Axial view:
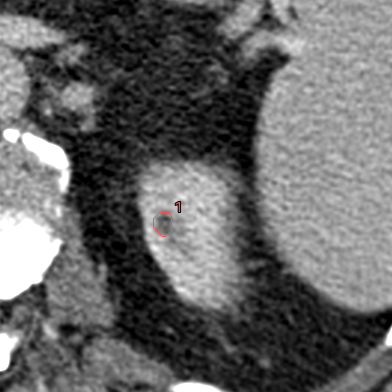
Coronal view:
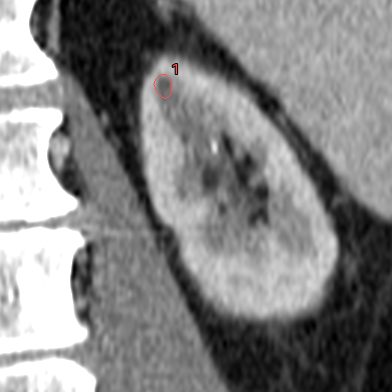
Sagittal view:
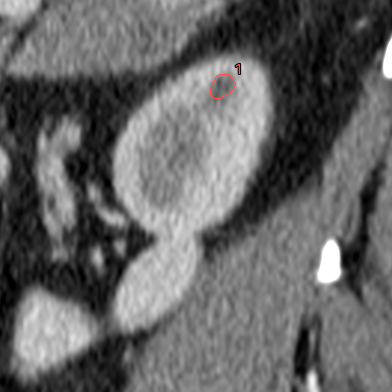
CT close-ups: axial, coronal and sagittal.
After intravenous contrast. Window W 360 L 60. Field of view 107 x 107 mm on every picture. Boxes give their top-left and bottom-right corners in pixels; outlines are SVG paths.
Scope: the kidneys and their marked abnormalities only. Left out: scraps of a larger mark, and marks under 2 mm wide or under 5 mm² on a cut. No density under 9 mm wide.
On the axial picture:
Left kidney tissue: outline M161 160H202L207 163H218L226 167L230 177L235 179L241 294L238 303L229 309H201L180 300L173 285L167 281V276L158 266V261L152 257L149 251L146 234L143 230V213L137 209V177L150 164Z; the slice crosses its upper third.
1. 6 by 5 mm abnormality of the left kidney, medial part.
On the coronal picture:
Left kidney tissue: outline M162 54H177L193 60L203 69L214 72L226 81L238 83L241 89L259 106L260 112L266 115L277 128L278 134L286 139L294 157L299 161L307 178L316 188L319 200L330 216L334 228L337 241V261L330 288L314 311L287 322H258L254 319L243 318L216 306L197 288L183 269L176 240L162 223L150 200L142 153L143 84L150 65Z.
1. 6 by 4 mm abnormality of the left kidney, medial upper third.
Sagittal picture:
Left kidney tissue: in two parts, outline M31 291L50 292L59 300L82 309L96 323L98 332L89 344L69 357L60 366L44 369L34 378L28 379L24 377L18 367L17 360L13 356L12 344L23 301Z and outline M216 54H251L260 61L271 84L272 106L267 139L262 146L257 166L240 202L233 207L221 223L214 226L200 239L199 266L189 288L182 293L180 300L149 323L132 329H121L113 322V304L121 282L127 276L134 260L150 244L151 238L141 226L133 222L116 196L114 180L116 144L122 128L128 122L136 107L143 103L149 94L155 92L161 83L171 80L178 72L189 69L196 61L207 59Z.
1. 7 by 5 mm abnormality of the left kidney, upper third.
The abnormality at x1=153 y1=212 x2=172 y2=237 (axial), x1=153 y1=74 x2=172 y2=99 (coronal) and x1=210 y1=74 x2=236 y2=99 (sagittal) is one and the same: left kidney, medial upper third, 4 x 6 x 6 mm (transverse x AP x craniocaudal).